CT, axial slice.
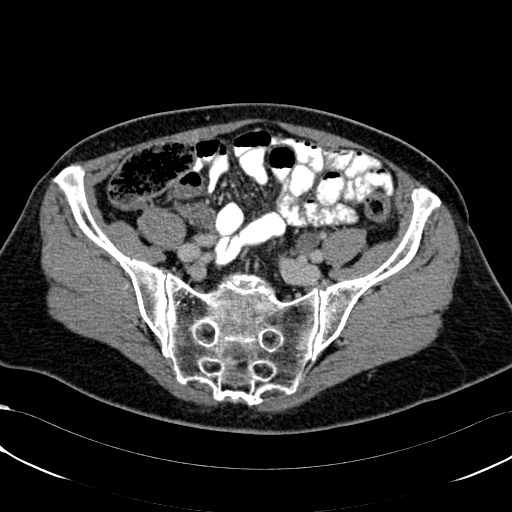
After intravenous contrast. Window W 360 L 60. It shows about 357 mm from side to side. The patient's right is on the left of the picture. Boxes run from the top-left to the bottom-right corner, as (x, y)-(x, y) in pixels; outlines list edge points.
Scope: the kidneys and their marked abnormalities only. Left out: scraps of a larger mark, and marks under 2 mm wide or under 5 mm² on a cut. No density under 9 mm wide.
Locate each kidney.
This slice is about 5 cm below the level of the kidneys and shows no kidney.
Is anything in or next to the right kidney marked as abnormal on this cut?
No.
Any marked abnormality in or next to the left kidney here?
No.